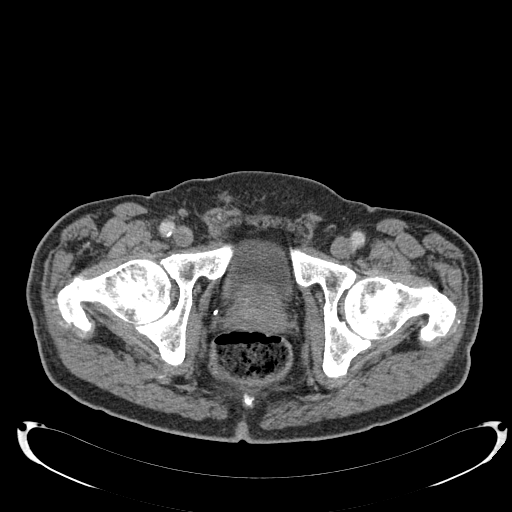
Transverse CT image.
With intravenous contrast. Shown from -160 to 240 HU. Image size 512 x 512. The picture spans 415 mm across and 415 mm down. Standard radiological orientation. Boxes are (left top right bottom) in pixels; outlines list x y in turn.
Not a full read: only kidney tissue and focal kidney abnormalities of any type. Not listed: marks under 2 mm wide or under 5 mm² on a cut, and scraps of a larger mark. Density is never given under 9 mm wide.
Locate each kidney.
The slice lies below the level of the kidneys, by roughly 18 cm; no kidney tissue is cut.
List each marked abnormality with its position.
None.